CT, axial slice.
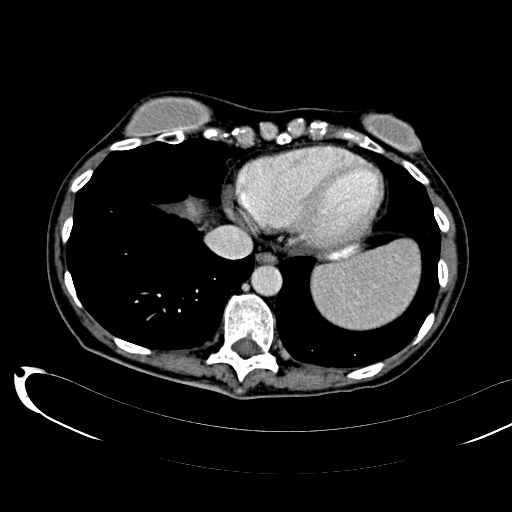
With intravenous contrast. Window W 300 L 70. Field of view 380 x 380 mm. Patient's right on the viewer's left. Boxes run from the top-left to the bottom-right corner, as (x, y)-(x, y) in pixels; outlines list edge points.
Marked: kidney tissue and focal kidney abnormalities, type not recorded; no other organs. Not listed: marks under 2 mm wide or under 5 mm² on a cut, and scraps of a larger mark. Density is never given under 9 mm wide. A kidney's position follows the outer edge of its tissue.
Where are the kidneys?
No kidney is on this slice, which lies roughly 3 cm above the level of the kidneys.
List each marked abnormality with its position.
None.